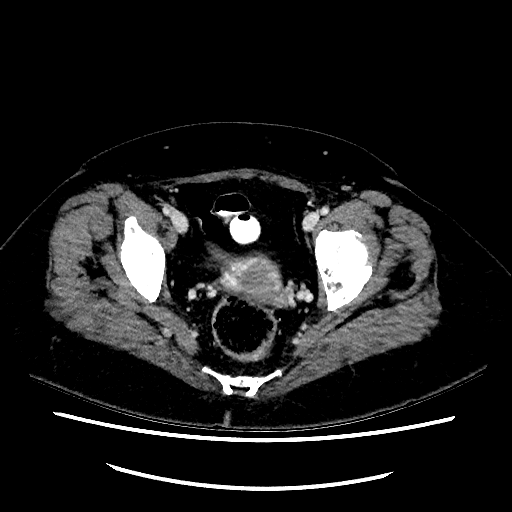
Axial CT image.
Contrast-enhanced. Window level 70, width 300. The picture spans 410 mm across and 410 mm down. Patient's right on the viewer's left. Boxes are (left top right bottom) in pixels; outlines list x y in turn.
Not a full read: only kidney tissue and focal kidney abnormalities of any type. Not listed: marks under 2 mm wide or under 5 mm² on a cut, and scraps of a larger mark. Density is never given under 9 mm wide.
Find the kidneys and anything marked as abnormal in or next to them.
This slice is roughly 10 cm below the level of the kidneys and shows no kidney.